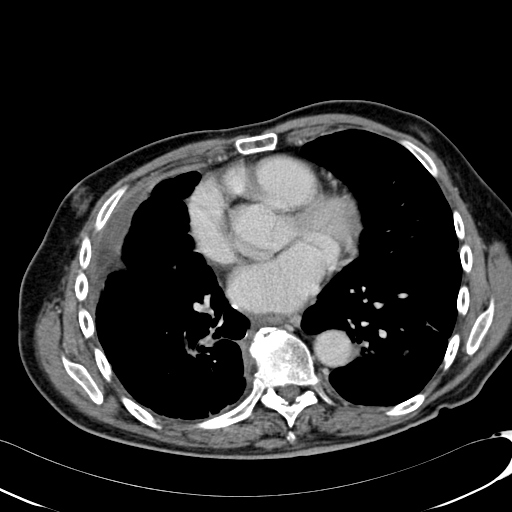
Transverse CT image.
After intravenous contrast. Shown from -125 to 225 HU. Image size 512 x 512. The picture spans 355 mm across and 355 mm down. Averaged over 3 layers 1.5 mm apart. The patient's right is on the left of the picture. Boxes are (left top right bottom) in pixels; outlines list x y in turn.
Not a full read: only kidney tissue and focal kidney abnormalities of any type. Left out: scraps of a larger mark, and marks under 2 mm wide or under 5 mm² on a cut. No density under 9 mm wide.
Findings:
No kidney is on this slice, which lies roughly 10 cm above the level of the kidneys.